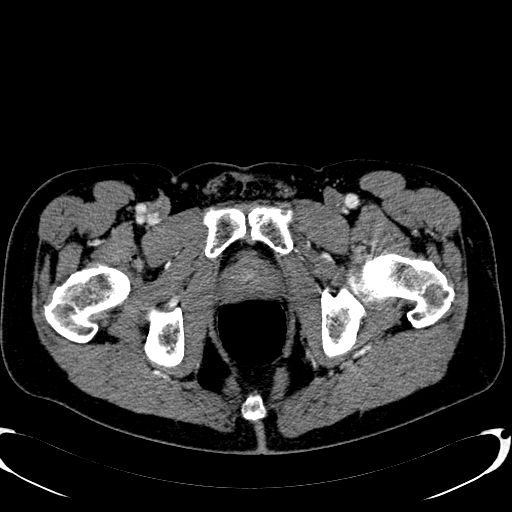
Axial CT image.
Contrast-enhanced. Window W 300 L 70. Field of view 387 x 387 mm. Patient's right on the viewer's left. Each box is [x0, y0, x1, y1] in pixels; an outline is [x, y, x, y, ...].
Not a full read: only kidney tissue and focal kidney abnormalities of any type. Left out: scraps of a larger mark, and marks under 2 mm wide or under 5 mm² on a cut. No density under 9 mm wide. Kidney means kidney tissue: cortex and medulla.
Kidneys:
No kidney is on this slice, which lies roughly 24 cm below the level of the kidney.